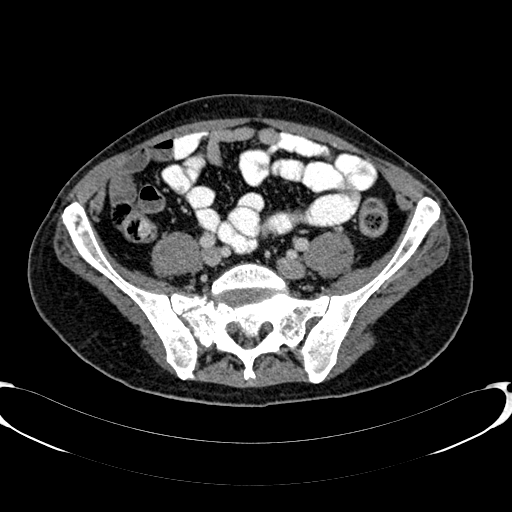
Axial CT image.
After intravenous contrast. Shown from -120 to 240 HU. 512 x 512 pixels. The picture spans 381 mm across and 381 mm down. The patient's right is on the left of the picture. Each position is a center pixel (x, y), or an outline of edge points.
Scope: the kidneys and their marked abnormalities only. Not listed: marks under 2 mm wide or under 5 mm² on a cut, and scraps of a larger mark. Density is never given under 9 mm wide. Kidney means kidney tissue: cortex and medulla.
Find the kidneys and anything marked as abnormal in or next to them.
No kidney is on this slice, which lies roughly 8 cm below the level of the kidneys.